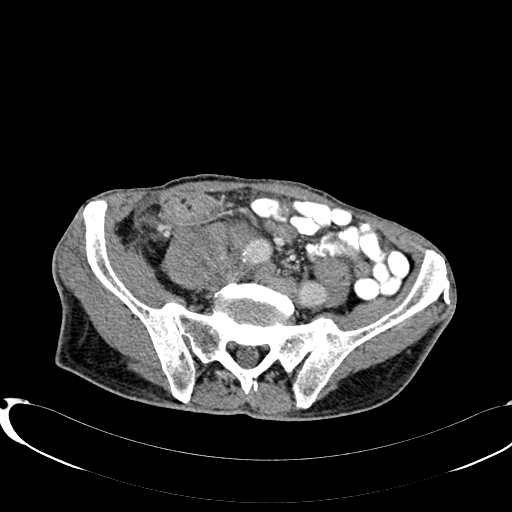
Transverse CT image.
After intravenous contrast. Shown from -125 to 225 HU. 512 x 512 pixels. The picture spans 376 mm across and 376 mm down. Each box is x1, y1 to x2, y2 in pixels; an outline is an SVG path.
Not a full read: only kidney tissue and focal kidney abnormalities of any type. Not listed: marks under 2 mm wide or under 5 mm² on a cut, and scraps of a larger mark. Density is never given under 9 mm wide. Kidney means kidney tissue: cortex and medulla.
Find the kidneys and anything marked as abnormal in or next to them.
This slice is about 8 cm below the level of the kidneys and shows no kidney.